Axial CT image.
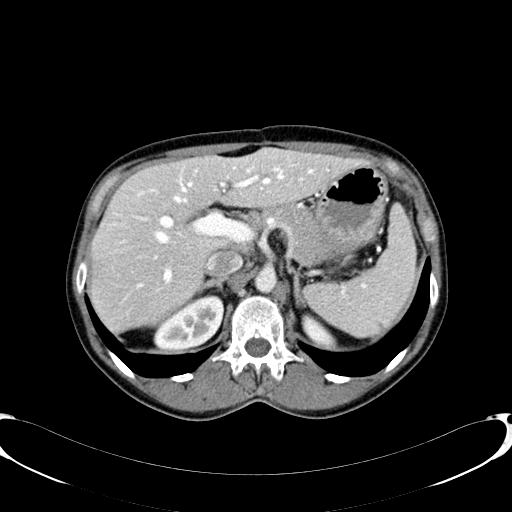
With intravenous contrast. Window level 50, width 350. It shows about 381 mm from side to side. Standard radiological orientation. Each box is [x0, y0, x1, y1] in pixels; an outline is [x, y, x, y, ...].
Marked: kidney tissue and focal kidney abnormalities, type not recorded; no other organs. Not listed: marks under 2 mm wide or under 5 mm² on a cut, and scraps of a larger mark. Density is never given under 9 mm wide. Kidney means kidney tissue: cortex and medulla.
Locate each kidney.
The right renal parenchyma is at [154, 295, 226, 353]; the slice crosses its upper third. Left kidney [300, 314, 337, 350]; the slice crosses its upper third.
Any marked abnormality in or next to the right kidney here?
No. The right kidney shows no marked lesion here.
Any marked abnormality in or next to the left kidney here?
No. No lesion is recorded in the left kidney on this cut.